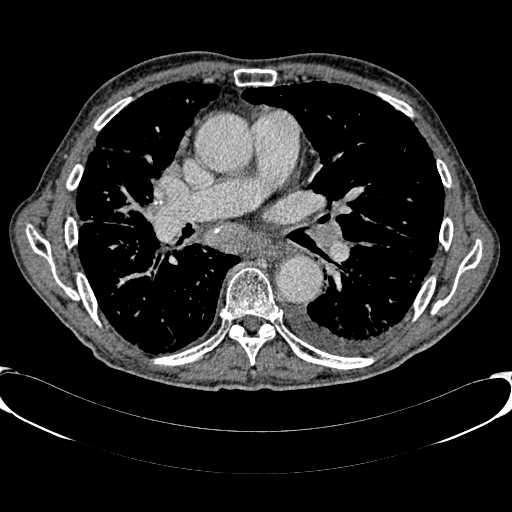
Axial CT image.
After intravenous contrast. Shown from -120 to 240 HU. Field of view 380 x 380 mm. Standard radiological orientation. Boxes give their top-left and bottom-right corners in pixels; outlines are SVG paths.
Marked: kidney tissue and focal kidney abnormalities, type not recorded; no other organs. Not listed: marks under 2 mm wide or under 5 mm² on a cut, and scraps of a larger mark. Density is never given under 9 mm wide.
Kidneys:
No kidney is on this slice, which lies about 13 cm above the level of the kidneys.